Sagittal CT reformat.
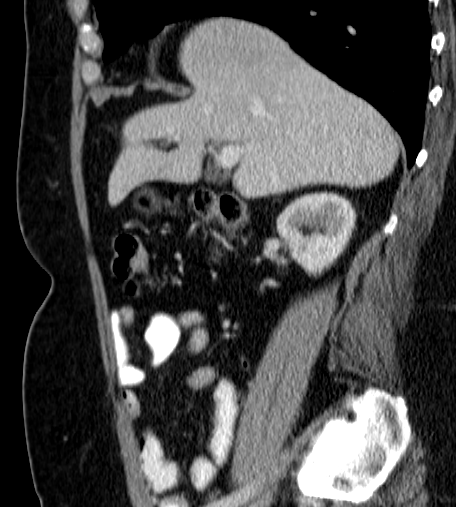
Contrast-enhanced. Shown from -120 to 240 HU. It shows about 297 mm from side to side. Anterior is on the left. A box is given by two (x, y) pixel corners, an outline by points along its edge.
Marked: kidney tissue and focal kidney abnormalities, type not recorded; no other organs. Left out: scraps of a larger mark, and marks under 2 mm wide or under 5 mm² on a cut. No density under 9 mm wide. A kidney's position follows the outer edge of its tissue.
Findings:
Right kidney tissue: (275, 190)-(357, 276).
The right kidney shows no marked focal lesion here.